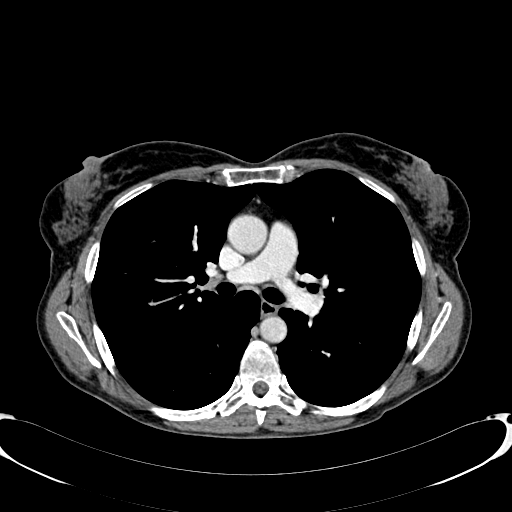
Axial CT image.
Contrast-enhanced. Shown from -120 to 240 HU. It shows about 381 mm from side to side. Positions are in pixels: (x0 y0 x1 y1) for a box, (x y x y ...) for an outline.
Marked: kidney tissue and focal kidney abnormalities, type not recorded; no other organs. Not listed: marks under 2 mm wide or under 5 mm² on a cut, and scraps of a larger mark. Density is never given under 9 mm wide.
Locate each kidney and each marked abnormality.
No kidney is on this slice, which lies roughly 15 cm above the level of the kidneys.